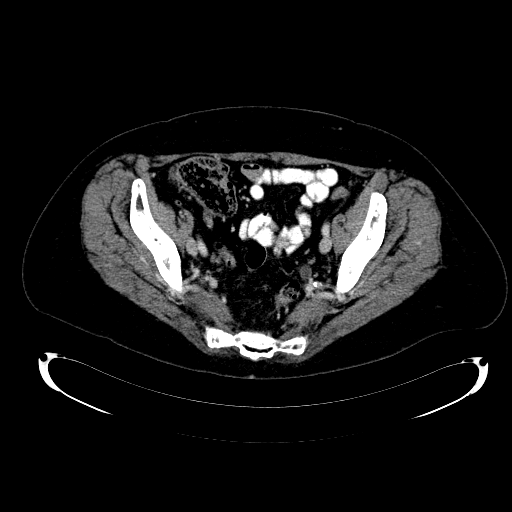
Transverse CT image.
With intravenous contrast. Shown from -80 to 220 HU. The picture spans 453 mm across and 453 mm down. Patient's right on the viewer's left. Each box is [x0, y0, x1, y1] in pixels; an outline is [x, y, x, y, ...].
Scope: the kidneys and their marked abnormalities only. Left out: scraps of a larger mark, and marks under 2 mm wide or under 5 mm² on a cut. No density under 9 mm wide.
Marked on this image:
No kidney is on this slice, which lies roughly 9 cm below the level of the kidneys.